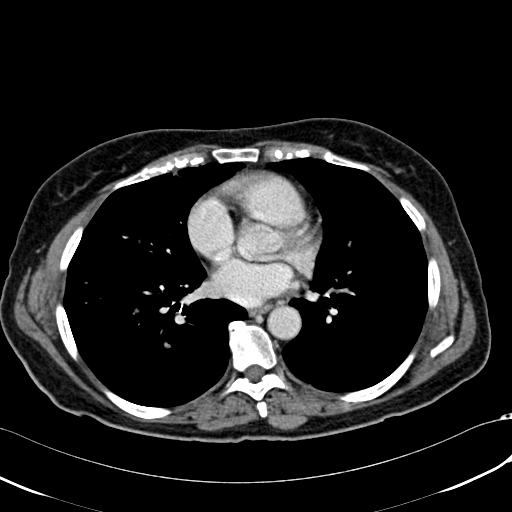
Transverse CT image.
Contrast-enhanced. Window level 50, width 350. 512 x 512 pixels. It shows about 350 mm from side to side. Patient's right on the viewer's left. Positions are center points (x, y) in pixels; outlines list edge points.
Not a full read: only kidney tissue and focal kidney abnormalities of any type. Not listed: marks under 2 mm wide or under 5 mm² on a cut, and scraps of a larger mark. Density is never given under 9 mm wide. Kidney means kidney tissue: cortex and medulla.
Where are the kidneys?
No kidney is on this slice, which lies roughly 12 cm above the level of the kidneys.
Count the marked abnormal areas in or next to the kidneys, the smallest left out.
None.